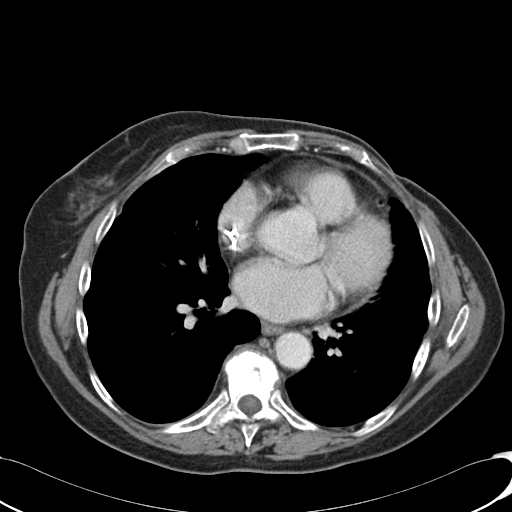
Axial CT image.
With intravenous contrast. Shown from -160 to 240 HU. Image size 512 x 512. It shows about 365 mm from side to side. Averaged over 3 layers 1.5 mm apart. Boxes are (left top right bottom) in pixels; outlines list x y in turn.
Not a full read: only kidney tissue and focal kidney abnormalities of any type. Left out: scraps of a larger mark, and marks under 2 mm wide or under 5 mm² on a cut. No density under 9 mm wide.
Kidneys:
This slice is roughly 9 cm above the level of the kidneys and shows no kidney.